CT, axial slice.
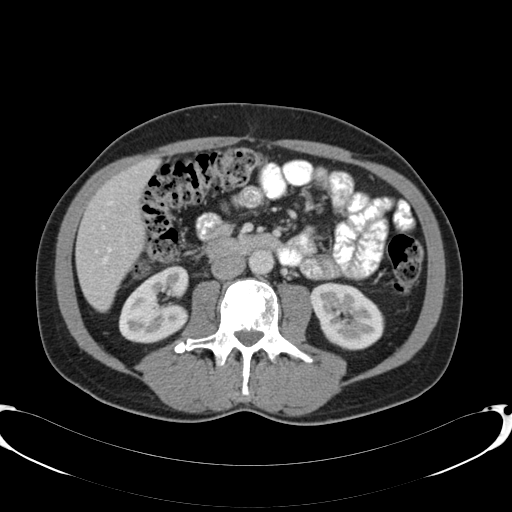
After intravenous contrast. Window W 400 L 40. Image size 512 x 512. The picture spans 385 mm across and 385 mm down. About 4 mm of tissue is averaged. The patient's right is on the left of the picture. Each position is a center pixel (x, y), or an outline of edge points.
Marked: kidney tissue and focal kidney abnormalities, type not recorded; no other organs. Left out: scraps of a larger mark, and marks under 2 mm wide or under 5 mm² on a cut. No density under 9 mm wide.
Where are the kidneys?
Right kidney tissue: outline (169, 267) (183, 267) (188, 275) (188, 283) (184, 293) (180, 297) (172, 297) (175, 295) (174, 294) (159, 292) (155, 296) (155, 307) (157, 309) (168, 309) (175, 306) (180, 307) (187, 314) (187, 321) (182, 327) (160, 341) (136, 342) (127, 339) (121, 334) (119, 329) (121, 310) (125, 302) (145, 282) (149, 280) (151, 278) (150, 277) (154, 277). Left kidney tissue: outline (326, 283) (338, 283) (354, 287) (363, 293) (364, 296) (367, 297) (367, 299) (374, 303) (382, 313) (383, 336) (370, 346) (363, 349) (349, 349) (330, 340) (323, 333) (321, 329) (321, 321) (318, 317) (316, 317) (311, 302) (312, 290) (315, 287) (318, 287) (319, 285).
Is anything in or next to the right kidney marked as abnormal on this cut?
No. The right kidney shows no marked abnormality here.
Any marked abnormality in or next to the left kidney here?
No. No abnormality is recorded in the left kidney on this cut.